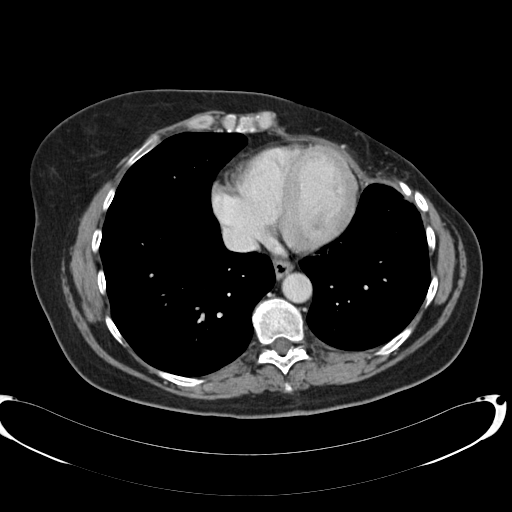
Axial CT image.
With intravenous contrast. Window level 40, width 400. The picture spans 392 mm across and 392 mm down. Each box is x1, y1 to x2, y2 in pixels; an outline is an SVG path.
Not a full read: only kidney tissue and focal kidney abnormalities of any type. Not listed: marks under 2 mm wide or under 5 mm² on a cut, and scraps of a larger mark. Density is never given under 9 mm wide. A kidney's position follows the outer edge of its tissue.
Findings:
The slice lies above the level of the kidneys, by about 7 cm; no kidney tissue is cut.